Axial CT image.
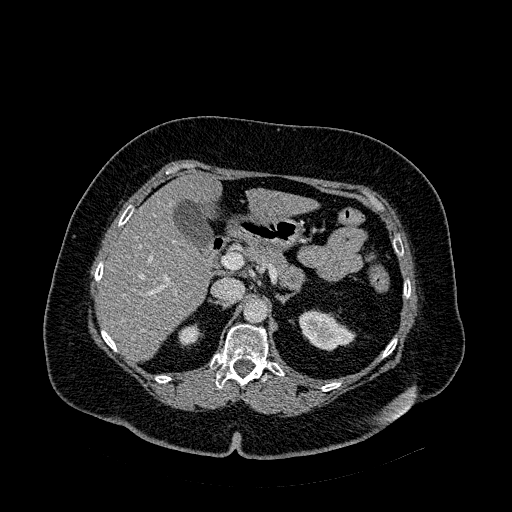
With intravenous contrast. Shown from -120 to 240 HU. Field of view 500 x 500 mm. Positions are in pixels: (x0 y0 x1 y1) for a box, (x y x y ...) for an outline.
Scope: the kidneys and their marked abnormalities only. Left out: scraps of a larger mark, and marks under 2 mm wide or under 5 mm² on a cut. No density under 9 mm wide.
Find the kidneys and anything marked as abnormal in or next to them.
Right kidney tissue: outline (189 328 195 328 197 330 198 334 197 337 194 341 184 343 182 341 182 333), at the level of its upper pole. Left kidney tissue: outline (310 312 321 313 333 317 342 328 348 330 352 334 350 342 344 345 339 344 332 349 324 349 313 344 309 338 304 335 302 327 300 326 300 318 304 314), at the level of its upper pole.
No focal lesion is recorded in either kidney on this cut.